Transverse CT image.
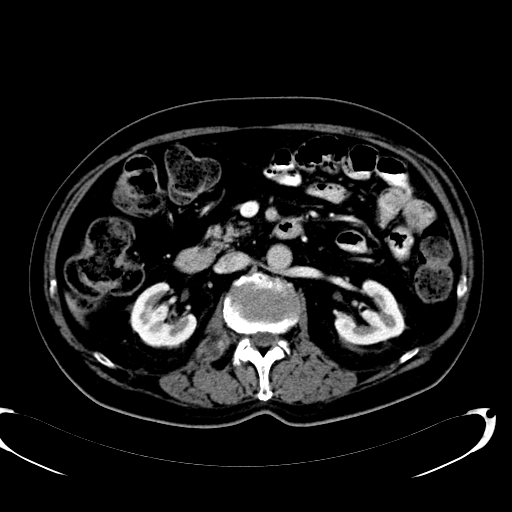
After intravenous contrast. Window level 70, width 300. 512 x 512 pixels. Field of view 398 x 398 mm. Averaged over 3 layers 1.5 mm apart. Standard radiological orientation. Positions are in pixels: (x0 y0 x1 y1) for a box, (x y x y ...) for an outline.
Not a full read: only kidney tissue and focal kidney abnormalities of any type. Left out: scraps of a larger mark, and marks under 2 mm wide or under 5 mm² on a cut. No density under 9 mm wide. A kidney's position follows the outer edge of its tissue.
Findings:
Right kidney (128 281 199 349), at the level of its interpolar region. The left renal parenchyma is at (333 278 407 347), at the level of its interpolar region.
The right kidney shows no marked focal lesion here.